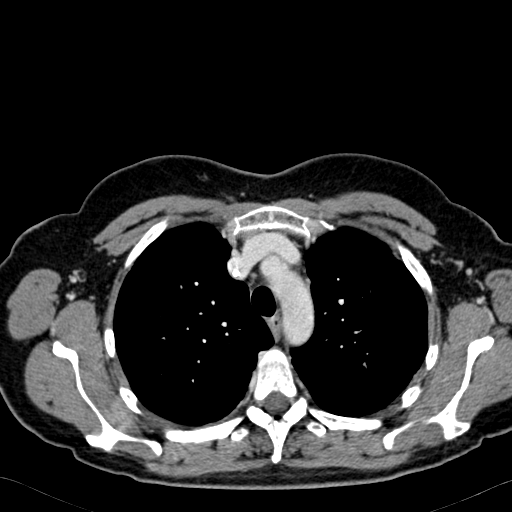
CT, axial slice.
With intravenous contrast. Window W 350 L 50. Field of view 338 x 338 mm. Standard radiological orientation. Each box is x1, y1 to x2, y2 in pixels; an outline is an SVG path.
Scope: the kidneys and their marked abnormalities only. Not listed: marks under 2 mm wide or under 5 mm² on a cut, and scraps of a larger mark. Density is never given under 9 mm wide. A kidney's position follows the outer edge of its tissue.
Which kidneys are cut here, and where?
This slice is about 18 cm above the level of the kidneys and shows no kidney.
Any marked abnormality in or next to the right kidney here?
No.
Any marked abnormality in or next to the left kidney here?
No.